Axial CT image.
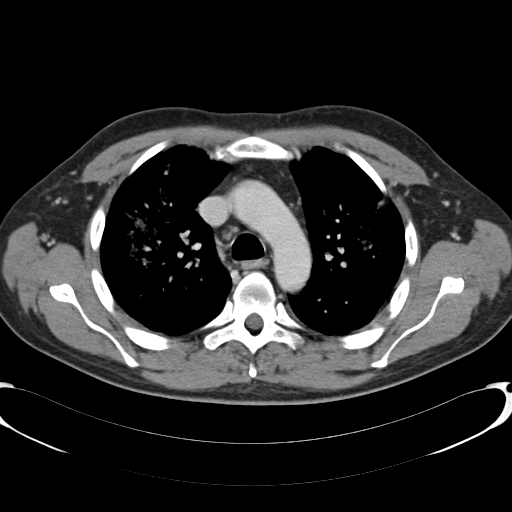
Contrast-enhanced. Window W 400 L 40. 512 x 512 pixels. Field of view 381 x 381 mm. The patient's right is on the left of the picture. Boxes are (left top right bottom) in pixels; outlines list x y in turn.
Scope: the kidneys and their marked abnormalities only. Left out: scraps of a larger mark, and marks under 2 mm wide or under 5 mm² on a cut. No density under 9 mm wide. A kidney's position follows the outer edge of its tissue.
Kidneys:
The slice lies above the level of the kidneys, by roughly 17 cm; no kidney tissue is cut.